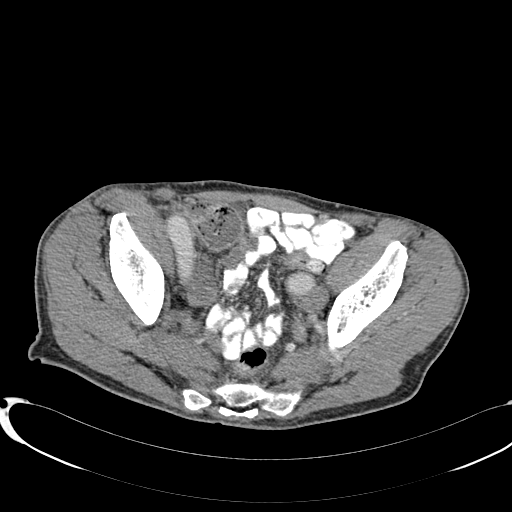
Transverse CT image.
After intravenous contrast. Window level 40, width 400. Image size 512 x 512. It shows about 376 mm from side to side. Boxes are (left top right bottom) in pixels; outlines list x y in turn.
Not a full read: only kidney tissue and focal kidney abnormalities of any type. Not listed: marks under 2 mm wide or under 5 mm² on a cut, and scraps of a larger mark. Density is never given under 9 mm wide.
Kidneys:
The slice lies below the level of the kidneys, by about 14 cm; no kidney tissue is cut.